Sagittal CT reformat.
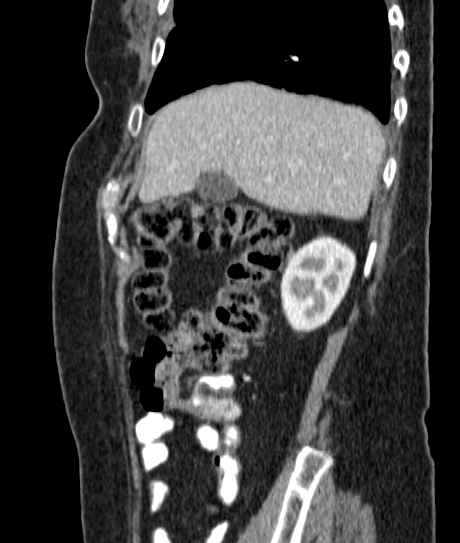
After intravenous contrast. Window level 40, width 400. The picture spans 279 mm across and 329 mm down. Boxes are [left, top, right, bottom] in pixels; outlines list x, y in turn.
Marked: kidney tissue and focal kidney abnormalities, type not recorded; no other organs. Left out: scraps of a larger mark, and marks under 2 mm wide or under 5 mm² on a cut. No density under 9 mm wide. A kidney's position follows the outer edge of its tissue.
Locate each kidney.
Right kidney tissue: outline [320, 238, 333, 238, 333, 241, 335, 243, 339, 243, 340, 245, 344, 245, 347, 248, 349, 248, 354, 253, 354, 270, 352, 275, 349, 277, 349, 282, 344, 295, 339, 301, 334, 312, 329, 317, 330, 319, 315, 329, 309, 332, 303, 332, 289, 320, 286, 314, 286, 306, 284, 304, 282, 297, 281, 281, 289, 267, 294, 253, 297, 253, 312, 241, 318, 240].
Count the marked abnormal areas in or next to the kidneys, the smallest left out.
None.
No focal abnormality is marked in the right kidney on this image.